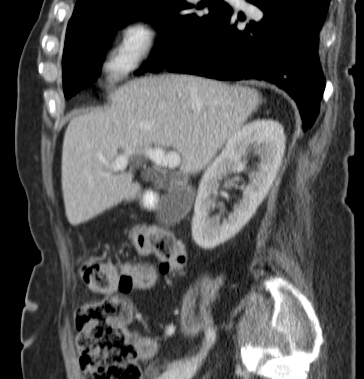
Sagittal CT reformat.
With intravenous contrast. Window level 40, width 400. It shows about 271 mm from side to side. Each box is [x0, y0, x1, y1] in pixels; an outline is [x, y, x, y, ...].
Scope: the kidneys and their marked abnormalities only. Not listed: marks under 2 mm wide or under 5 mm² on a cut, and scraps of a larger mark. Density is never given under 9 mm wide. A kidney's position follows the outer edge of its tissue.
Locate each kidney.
Right kidney tissue: [190, 117, 288, 251].
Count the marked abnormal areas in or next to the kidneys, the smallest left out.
None.
The right kidney shows no marked abnormality here.